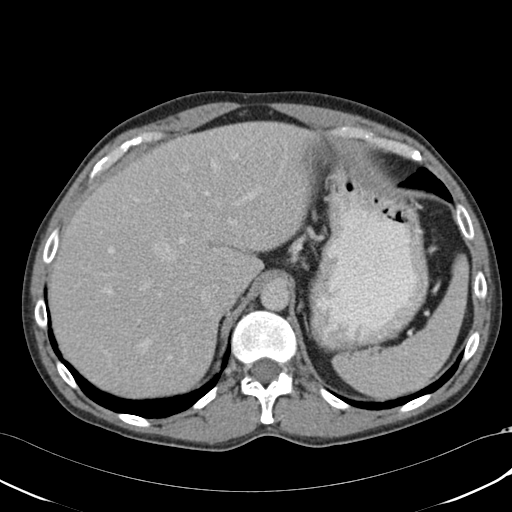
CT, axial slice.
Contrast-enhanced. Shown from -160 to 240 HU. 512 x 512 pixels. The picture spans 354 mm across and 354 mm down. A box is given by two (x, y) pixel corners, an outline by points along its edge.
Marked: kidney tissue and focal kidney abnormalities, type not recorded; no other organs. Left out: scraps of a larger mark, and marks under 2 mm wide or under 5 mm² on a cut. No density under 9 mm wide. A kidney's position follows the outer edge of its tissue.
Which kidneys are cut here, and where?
The slice lies above the level of the kidneys, by less than 3 cm; no kidney tissue is cut.
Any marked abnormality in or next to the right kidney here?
No.
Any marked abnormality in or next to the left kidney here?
No.